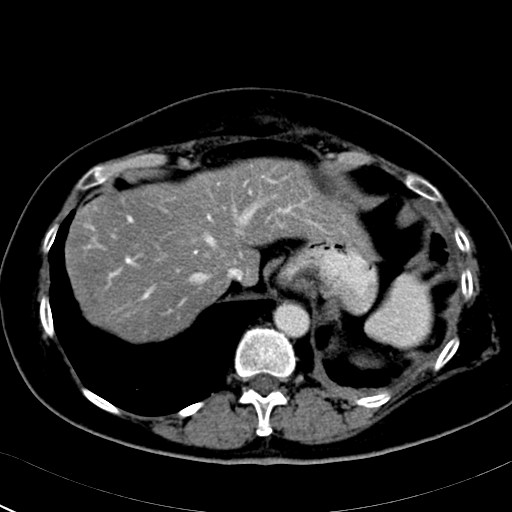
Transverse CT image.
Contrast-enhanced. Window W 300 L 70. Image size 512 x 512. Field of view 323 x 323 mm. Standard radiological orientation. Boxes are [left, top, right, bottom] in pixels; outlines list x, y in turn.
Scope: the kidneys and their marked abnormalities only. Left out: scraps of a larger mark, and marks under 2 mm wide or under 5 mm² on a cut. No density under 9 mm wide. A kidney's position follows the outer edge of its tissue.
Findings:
The slice lies above the level of the kidneys, by about 4 cm; no kidney tissue is cut.